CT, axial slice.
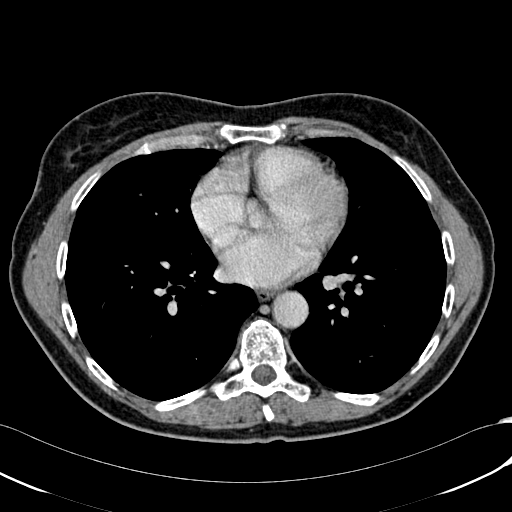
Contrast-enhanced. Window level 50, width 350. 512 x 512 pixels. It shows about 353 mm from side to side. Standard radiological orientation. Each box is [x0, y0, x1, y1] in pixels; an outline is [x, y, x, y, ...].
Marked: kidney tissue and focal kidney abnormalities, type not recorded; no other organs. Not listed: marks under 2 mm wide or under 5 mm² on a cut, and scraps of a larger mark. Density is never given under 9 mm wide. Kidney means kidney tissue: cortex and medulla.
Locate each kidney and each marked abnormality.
No kidney is on this slice, which lies roughly 10 cm above the level of the kidneys.